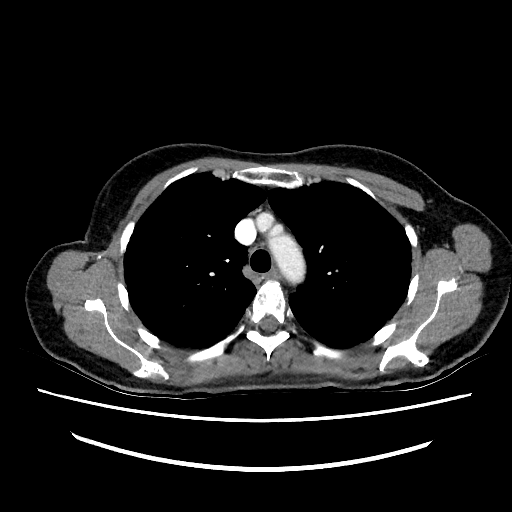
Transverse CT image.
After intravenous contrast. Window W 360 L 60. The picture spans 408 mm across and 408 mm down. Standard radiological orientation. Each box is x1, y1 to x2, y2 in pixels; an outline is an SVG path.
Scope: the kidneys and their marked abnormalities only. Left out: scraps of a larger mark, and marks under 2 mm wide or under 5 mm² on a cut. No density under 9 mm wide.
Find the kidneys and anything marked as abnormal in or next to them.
No kidney is on this slice, which lies roughly 19 cm above the level of the kidneys.